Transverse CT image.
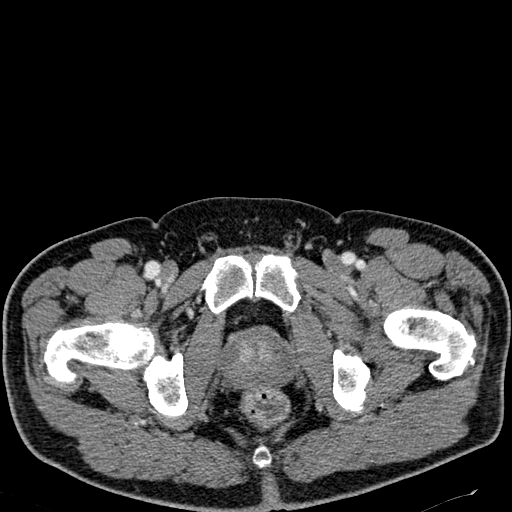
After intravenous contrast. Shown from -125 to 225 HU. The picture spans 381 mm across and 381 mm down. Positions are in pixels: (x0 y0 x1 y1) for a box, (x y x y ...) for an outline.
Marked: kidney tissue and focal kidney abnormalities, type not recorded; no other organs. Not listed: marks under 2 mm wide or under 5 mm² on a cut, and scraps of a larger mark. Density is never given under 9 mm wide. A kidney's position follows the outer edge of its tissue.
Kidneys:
This slice is about 22 cm below the level of the kidneys and shows no kidney.